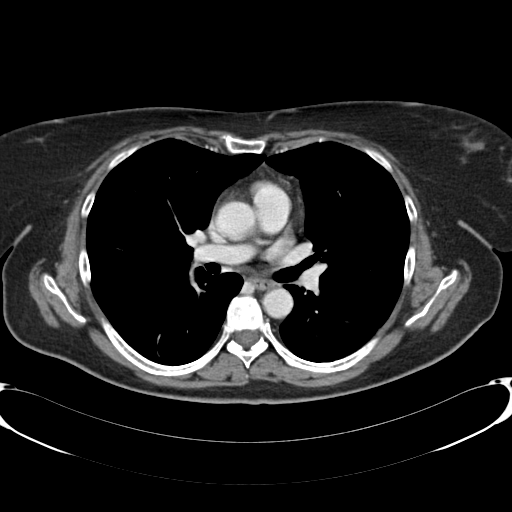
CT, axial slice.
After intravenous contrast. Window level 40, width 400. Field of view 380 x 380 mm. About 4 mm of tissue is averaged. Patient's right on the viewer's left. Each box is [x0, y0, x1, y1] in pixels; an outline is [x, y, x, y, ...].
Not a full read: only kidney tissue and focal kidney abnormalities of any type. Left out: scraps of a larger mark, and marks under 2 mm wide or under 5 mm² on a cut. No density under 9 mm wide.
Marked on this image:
The slice lies above the level of the kidney, by roughly 15 cm; no kidney tissue is cut.